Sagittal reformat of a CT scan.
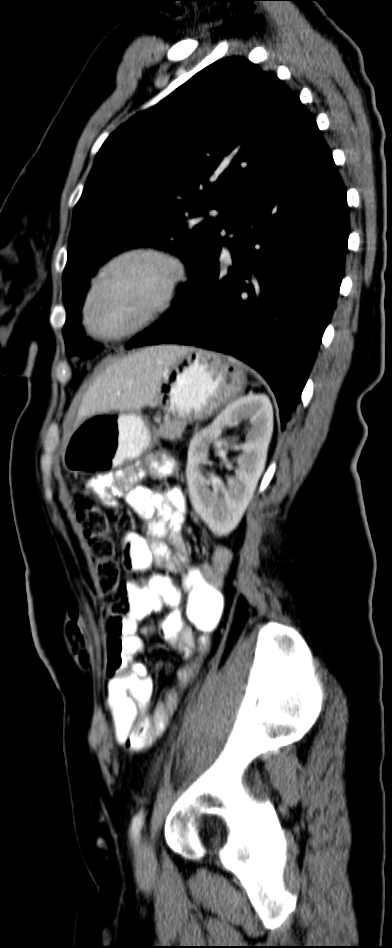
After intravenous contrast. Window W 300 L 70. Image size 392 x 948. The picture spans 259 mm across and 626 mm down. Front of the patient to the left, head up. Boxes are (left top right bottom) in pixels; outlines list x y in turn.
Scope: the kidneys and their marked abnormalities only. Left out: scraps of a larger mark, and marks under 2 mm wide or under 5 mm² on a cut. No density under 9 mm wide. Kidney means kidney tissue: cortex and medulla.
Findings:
Left kidney (184 392 275 538).
The left kidney shows no marked abnormality here.